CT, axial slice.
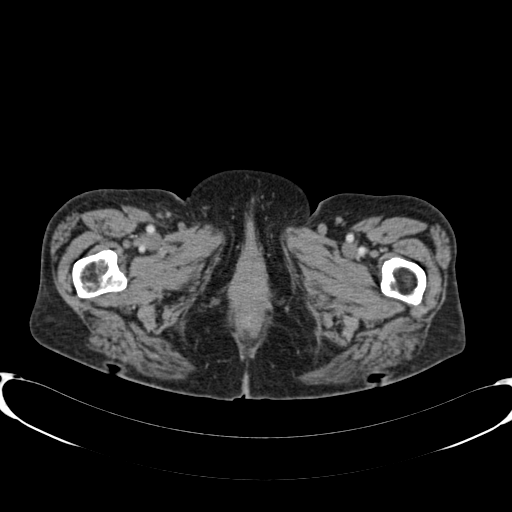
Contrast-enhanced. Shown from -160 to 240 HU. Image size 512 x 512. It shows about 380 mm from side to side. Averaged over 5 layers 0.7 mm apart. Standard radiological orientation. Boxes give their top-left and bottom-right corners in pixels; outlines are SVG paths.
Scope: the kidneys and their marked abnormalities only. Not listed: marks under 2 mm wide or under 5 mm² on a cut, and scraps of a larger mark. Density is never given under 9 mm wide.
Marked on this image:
The slice lies below the level of the kidney, by roughly 19 cm; no kidney tissue is cut.